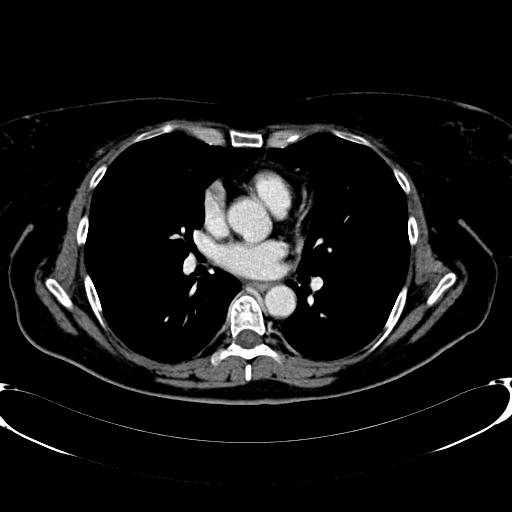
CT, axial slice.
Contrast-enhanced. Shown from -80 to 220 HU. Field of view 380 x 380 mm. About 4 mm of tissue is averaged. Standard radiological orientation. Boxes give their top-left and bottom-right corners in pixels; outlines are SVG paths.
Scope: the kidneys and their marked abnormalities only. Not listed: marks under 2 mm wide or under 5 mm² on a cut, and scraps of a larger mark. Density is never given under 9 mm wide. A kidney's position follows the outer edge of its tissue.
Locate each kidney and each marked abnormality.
This slice is about 14 cm above the level of the kidney and shows no kidney.